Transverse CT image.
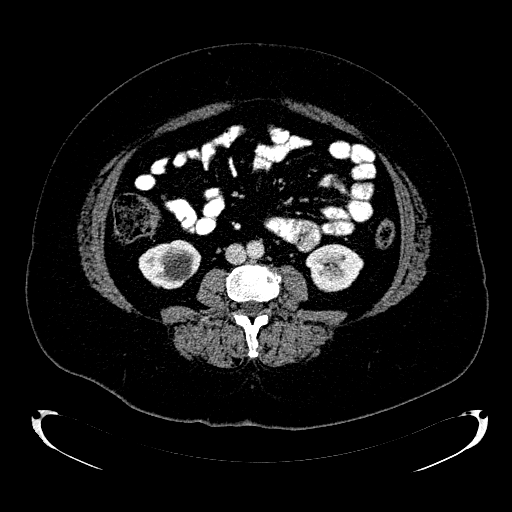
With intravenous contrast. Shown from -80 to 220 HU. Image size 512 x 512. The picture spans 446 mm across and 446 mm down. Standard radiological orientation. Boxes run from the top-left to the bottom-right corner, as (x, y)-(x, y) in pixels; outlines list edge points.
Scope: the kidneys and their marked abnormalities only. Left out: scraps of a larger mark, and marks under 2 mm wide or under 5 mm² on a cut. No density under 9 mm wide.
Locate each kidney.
Right kidney tissue: outline (175, 240) (182, 240) (191, 245) (200, 255) (200, 265) (197, 270) (191, 274) (193, 260) (190, 256) (183, 254) (170, 255) (164, 263) (162, 274) (172, 280) (179, 282) (187, 278) (188, 280) (180, 287) (174, 289) (156, 286) (141, 271) (140, 258) (150, 249); the slice crosses its lower pole. Left kidney tissue: (305, 242)-(366, 294), cut through its lower pole.
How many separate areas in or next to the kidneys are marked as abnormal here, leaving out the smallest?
One.
30 by 25 mm focal abnormality of the right kidney, medial part, at (161, 253)-(194, 283); mean about 15 HU, lower than the kidney tissue beside it (about 160 HU).
The left kidney shows no marked focal abnormality here.